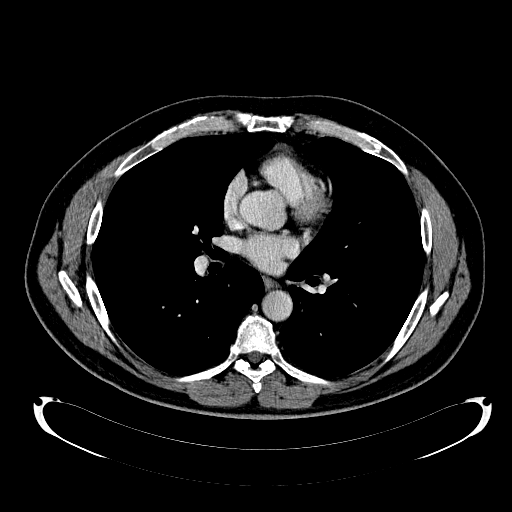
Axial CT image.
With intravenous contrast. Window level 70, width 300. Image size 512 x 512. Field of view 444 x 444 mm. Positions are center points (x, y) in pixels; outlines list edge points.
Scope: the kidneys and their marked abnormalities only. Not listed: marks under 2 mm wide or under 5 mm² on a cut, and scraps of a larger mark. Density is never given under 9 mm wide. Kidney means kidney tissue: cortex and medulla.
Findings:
This slice is roughly 15 cm above the level of the kidneys and shows no kidney.